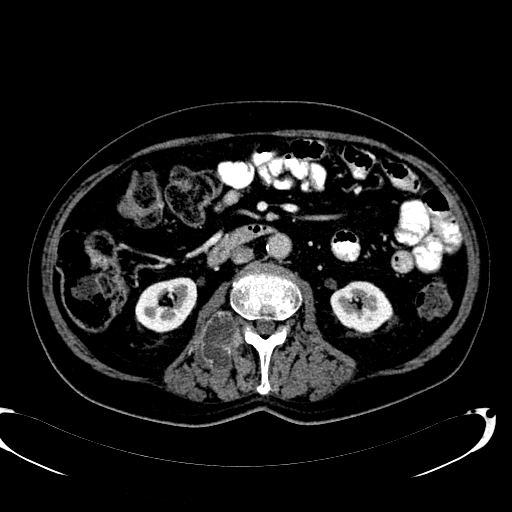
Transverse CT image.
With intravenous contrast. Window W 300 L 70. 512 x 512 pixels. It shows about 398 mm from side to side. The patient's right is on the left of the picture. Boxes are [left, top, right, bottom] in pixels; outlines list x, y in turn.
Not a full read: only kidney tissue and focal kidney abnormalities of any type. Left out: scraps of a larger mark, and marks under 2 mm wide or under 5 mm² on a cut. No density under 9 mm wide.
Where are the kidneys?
The right renal parenchyma is at [133, 275, 199, 334]. Left kidney tissue: [329, 279, 394, 334]; the slice crosses its lower third.
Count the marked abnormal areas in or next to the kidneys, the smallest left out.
None to list on this cut.
No focal abnormality is marked in the left kidney on this image.